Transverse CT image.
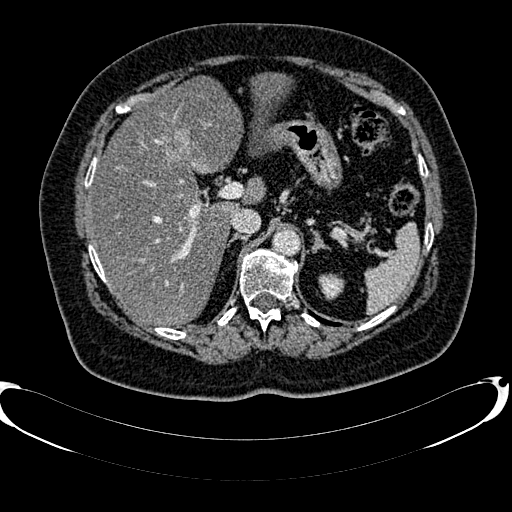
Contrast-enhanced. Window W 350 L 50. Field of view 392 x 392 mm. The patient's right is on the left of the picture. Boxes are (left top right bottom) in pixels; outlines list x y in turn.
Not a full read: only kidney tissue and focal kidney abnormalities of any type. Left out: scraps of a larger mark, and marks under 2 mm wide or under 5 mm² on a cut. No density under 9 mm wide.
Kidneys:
No right kidney on this image. The left renal parenchyma is at (319 273 345 301), at the level of its upper pole.
No focal abnormality is marked in the left kidney on this image.